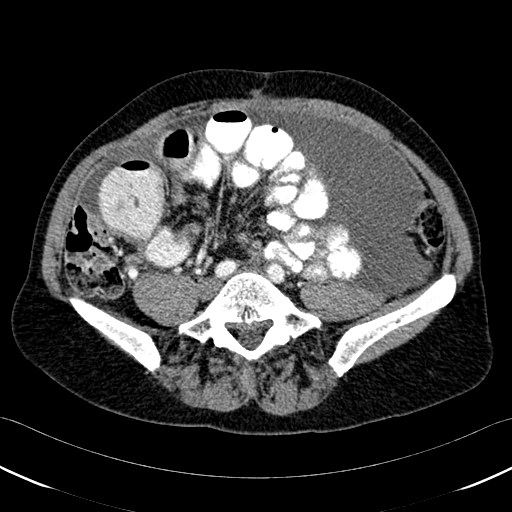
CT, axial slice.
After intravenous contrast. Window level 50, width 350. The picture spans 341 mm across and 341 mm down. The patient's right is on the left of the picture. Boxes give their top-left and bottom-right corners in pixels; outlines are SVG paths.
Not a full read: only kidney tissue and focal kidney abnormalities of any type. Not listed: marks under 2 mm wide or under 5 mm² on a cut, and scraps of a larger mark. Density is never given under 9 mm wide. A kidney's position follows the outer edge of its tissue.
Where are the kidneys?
No kidney is on this slice, which lies roughly 6 cm below the level of the kidneys.
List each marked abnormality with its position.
None.